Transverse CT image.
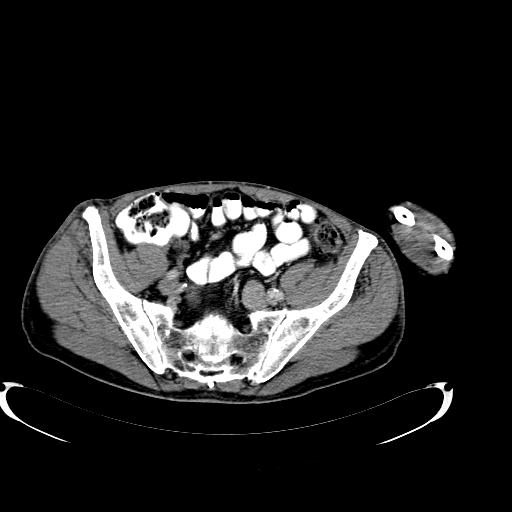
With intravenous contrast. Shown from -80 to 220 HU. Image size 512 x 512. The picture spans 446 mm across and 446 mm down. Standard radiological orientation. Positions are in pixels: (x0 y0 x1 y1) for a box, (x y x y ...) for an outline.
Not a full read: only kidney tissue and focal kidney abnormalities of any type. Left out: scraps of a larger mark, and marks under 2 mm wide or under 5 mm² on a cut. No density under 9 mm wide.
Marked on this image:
This slice is roughly 9 cm below the level of the kidneys and shows no kidney.